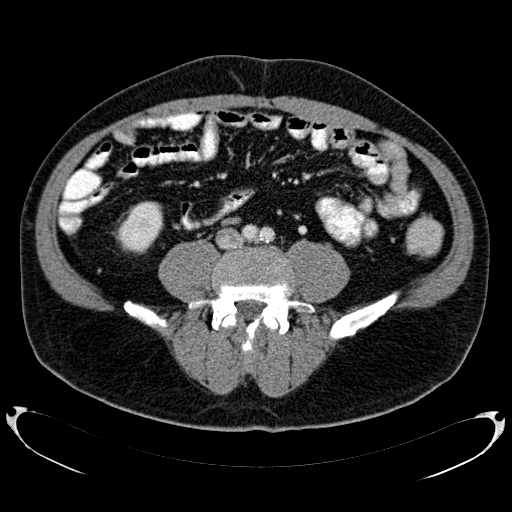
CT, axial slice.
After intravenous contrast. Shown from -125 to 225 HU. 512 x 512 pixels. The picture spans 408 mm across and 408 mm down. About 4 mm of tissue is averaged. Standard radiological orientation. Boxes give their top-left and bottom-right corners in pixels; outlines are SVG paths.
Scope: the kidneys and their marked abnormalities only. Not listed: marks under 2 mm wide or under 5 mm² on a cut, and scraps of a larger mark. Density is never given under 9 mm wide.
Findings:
Right kidney tissue: x1=117 y1=200 x2=165 y2=254; the slice crosses its lower third. The left kidney is not seen on this cut.
No focal abnormality is marked in the right kidney on this image.